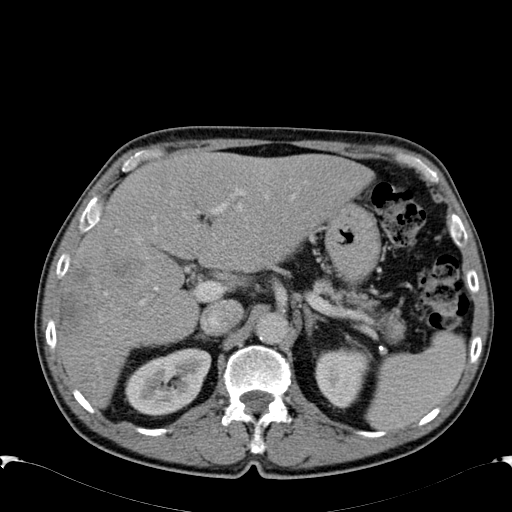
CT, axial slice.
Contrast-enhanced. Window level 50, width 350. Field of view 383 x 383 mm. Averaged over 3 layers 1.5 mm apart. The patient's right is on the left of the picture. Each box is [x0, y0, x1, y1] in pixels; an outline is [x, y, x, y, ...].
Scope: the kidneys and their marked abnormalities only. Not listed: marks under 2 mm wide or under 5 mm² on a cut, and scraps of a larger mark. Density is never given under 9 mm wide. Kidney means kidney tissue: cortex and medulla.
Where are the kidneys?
The right renal parenchyma is at [125, 347, 213, 416]. Left kidney tissue: [314, 349, 370, 410], at the level of its upper pole.
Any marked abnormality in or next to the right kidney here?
No. No focal abnormality is marked in the right kidney on this image.
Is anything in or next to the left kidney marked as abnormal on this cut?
No. No lesion is recorded in the left kidney on this cut.